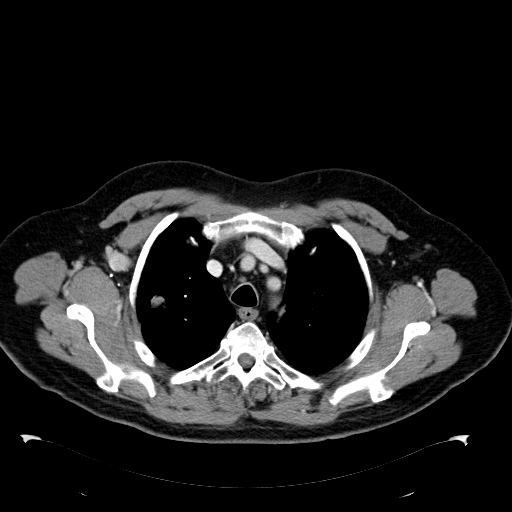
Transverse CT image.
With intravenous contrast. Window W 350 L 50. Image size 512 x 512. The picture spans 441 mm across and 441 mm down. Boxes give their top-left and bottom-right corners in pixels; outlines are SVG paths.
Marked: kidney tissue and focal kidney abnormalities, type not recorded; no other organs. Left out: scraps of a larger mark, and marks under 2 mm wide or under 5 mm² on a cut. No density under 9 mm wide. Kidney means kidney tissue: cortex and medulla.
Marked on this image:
This slice is roughly 20 cm above the level of the kidneys and shows no kidney.